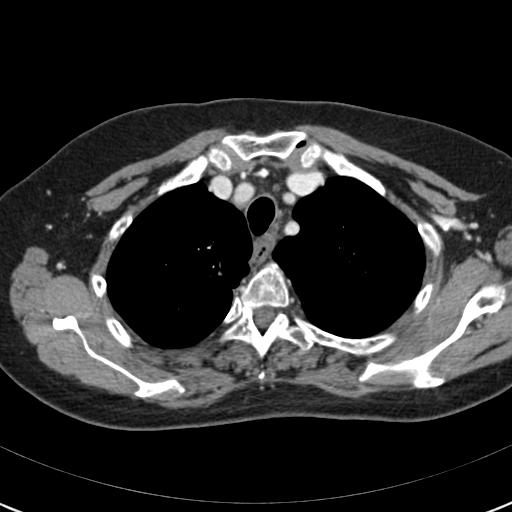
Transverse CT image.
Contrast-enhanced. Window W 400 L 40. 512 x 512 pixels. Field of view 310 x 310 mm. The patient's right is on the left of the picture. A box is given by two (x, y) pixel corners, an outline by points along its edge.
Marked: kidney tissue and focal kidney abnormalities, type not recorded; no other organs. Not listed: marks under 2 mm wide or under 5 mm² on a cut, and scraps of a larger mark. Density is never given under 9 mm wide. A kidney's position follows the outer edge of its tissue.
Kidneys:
This slice is roughly 21 cm above the level of the kidneys and shows no kidney.